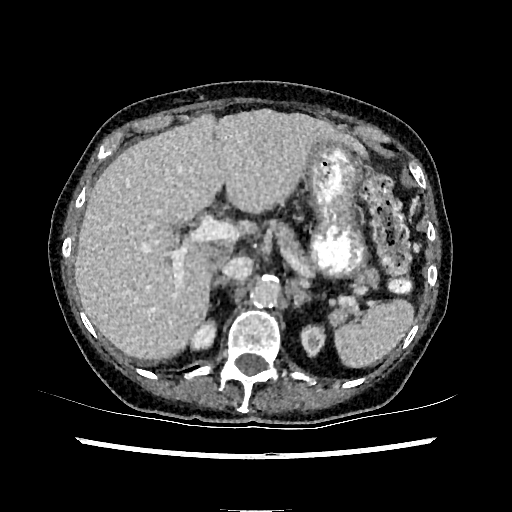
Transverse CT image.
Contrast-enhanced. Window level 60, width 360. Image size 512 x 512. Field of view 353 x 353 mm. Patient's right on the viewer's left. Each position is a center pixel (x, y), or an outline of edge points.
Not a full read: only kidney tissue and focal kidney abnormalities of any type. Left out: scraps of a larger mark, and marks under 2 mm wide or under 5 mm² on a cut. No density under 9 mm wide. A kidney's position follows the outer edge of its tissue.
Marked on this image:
Right kidney tissue: outline (209, 322) (213, 322) (215, 327) (213, 342) (209, 346) (204, 347) (201, 349) (194, 349) (192, 347) (192, 344) (194, 341) (194, 336) (196, 334) (197, 330), at the level of its upper third. Left kidney tissue: outline (309, 326) (319, 326) (323, 329) (325, 336) (325, 340) (319, 351) (312, 357) (304, 347) (304, 343) (302, 339) (303, 330); the slice crosses its upper third.
No focal lesion is recorded in either kidney on this cut.